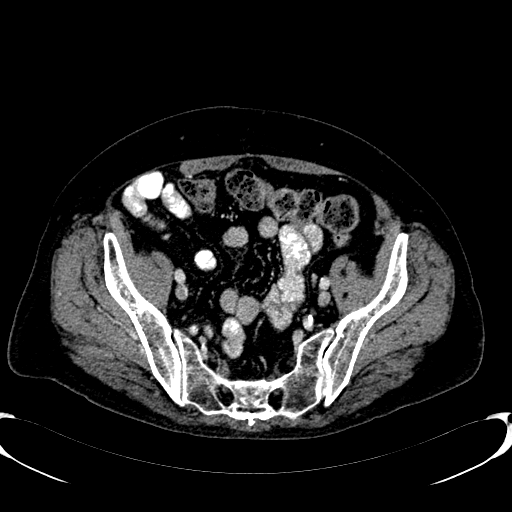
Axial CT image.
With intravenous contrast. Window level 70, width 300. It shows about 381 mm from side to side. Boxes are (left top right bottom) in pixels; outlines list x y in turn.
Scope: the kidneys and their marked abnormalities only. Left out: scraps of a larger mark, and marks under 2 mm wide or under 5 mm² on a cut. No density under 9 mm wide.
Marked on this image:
No kidney is on this slice, which lies about 7 cm below the level of the kidney.